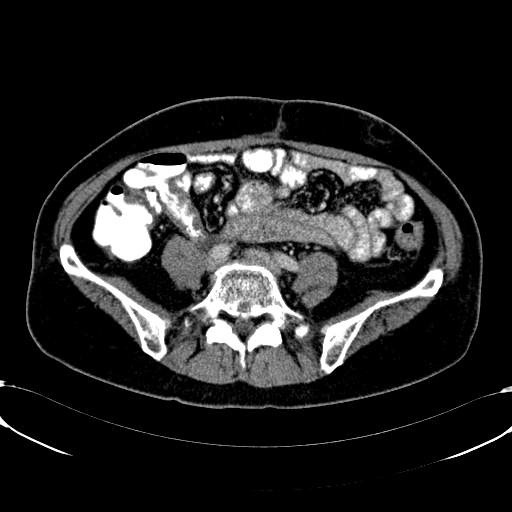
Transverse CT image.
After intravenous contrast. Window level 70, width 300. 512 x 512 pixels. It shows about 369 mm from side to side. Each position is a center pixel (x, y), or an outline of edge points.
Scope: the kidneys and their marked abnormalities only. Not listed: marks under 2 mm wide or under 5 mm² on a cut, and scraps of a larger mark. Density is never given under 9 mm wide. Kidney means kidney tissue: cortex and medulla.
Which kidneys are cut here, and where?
This slice is about 5 cm below the level of the kidneys and shows no kidney.
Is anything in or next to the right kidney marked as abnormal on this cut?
No.
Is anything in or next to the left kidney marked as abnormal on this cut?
No.